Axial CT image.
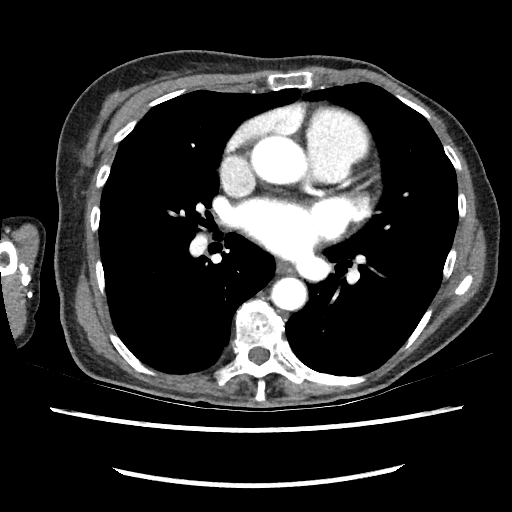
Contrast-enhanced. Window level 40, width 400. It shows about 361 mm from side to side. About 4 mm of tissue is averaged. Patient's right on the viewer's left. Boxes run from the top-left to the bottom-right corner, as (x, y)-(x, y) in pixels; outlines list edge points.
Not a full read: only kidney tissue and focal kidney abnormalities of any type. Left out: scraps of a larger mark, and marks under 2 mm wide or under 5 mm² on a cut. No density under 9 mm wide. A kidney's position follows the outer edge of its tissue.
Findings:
No kidney is on this slice, which lies about 8 cm above the level of the kidneys.